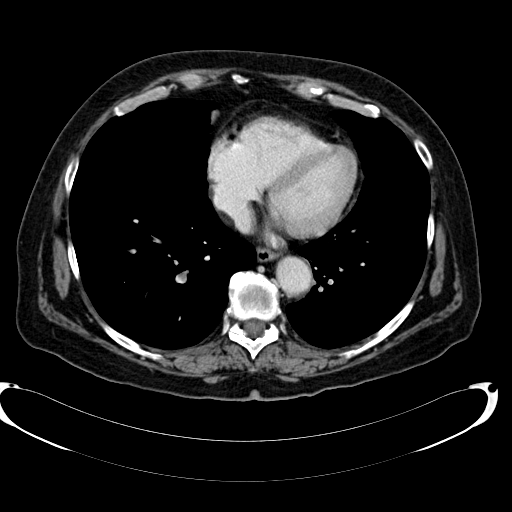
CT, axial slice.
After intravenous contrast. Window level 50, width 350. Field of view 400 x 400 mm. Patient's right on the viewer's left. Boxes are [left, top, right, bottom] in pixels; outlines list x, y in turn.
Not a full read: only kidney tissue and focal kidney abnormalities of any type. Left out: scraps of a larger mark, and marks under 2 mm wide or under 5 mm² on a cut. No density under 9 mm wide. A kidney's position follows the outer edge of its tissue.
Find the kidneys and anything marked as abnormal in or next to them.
No kidney is on this slice, which lies roughly 9 cm above the level of the kidneys.